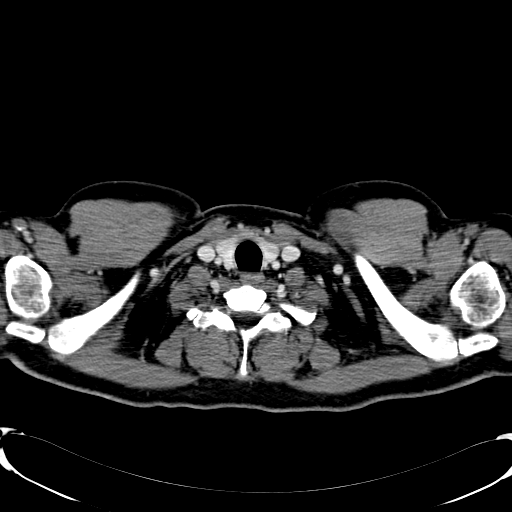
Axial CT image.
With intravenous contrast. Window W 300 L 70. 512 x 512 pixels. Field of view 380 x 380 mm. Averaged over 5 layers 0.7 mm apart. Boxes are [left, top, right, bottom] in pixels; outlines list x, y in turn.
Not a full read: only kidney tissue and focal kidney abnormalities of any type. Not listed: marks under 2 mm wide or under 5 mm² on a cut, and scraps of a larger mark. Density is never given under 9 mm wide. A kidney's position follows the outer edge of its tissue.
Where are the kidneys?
This slice is about 26 cm above the level of the kidneys and shows no kidney.
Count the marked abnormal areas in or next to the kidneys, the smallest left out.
None.